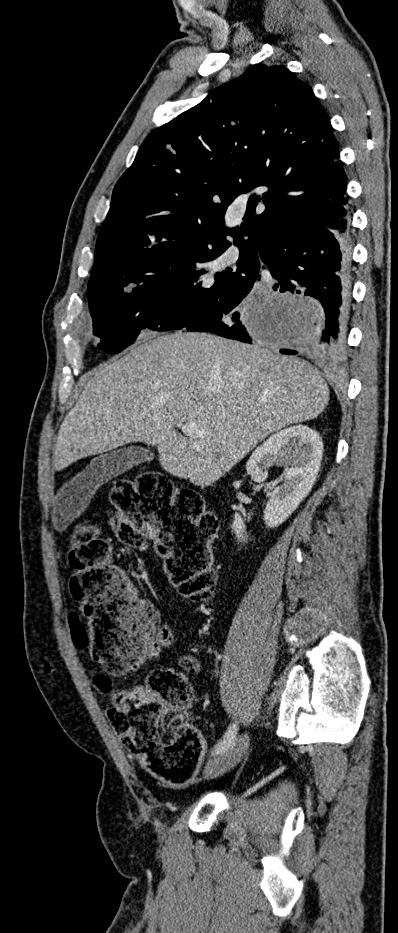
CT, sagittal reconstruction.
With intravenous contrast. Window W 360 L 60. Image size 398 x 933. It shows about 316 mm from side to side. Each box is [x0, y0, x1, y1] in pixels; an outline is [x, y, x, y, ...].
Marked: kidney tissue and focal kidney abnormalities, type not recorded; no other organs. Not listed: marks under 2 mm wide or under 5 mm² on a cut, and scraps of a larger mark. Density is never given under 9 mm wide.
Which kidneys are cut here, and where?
Right kidney tissue: in two parts, outline [236, 512, 239, 512, 241, 514, 241, 517, 245, 524, 245, 527, 247, 530, 247, 534, 245, 536, 238, 536, 233, 533, 232, 523, 235, 519, 234, 514] and outline [295, 425, 305, 425, 313, 429, 320, 435, 323, 443, 323, 458, 321, 463, 321, 469, 310, 492, 297, 507, 294, 513, 282, 523, 275, 525, 265, 525, 266, 517, 264, 515, 267, 502, 272, 494, 271, 491, 275, 486, 283, 485, 286, 482, 282, 475, 287, 470, 287, 469, 280, 464, 274, 464, 267, 469, 268, 477, 266, 481, 250, 483, 251, 475, 246, 469, 246, 463, 255, 451, 275, 433, 287, 427].
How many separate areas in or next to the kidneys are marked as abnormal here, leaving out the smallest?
None.
No focal abnormality is marked in the right kidney on this image.